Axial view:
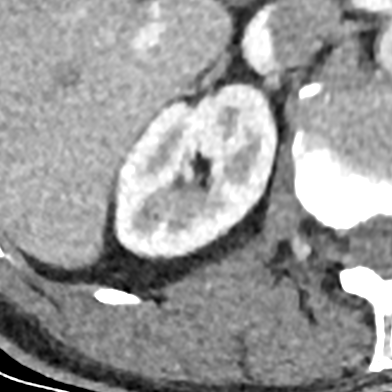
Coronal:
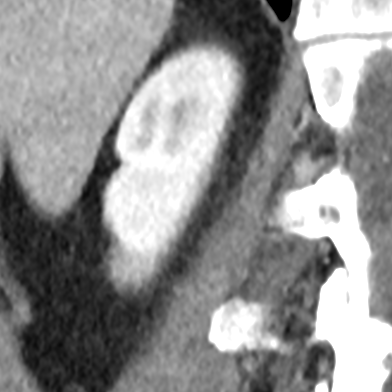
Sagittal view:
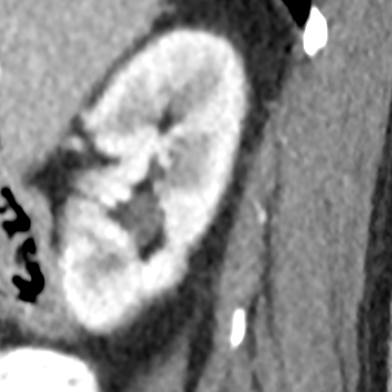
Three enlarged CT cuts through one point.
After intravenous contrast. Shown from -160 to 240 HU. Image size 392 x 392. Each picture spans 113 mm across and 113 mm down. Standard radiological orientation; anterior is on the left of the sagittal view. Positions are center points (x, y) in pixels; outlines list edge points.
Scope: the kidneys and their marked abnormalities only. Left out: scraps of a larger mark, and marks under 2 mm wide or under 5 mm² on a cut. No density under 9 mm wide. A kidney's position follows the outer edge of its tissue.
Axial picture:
Right kidney tissue: outline (231, 86) (253, 87) (259, 90) (266, 97) (269, 115) (273, 118) (275, 157) (266, 186) (262, 189) (259, 200) (249, 206) (235, 224) (225, 229) (216, 239) (201, 244) (197, 249) (187, 254) (144, 256) (130, 251) (125, 244) (118, 240) (116, 206) (120, 197) (121, 167) (128, 156) (131, 145) (168, 106) (172, 104) (195, 106) (219, 93) (224, 87).
No focal abnormality is marked in the right kidney on this image.
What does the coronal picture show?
Right kidney tissue: outline (195, 50) (219, 51) (229, 58) (234, 65) (235, 91) (224, 131) (199, 197) (172, 241) (168, 252) (151, 271) (141, 275) (124, 274) (116, 264) (115, 242) (105, 221) (104, 214) (107, 187) (121, 167) (121, 160) (117, 154) (117, 137) (122, 129) (123, 121) (130, 105) (147, 82) (169, 62) (186, 52).
No focal abnormality is recorded in the right kidney on this cut.
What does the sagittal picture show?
Right kidney tissue: outline (182, 24) (200, 24) (206, 30) (224, 37) (239, 57) (243, 76) (243, 114) (236, 152) (227, 183) (200, 237) (184, 249) (180, 268) (174, 281) (166, 288) (138, 303) (123, 321) (105, 330) (90, 330) (74, 321) (58, 291) (60, 257) (66, 239) (66, 222) (70, 206) (83, 200) (100, 203) (109, 217) (120, 226) (134, 243) (138, 255) (142, 258) (147, 258) (158, 252) (166, 245) (167, 239) (164, 219) (158, 205) (160, 183) (163, 176) (159, 162) (156, 159) (133, 161) (122, 156) (108, 154) (96, 144) (95, 138) (88, 127) (88, 117) (115, 75) (137, 53) (162, 35).
The right kidney shows no marked focal abnormality here.